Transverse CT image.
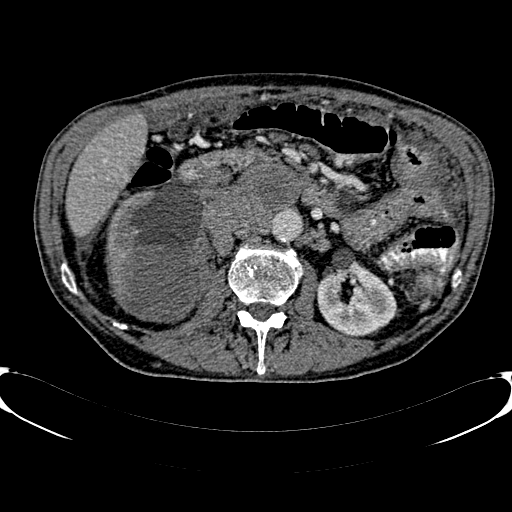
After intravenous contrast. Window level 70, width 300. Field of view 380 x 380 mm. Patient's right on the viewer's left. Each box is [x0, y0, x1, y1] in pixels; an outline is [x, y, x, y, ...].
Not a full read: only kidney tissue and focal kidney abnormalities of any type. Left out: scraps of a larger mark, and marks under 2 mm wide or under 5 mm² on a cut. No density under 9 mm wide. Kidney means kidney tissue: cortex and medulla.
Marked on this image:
Right kidney tissue: in two parts, outline [141, 192, 155, 193, 152, 201, 142, 209, 126, 227, 128, 232, 132, 236, 133, 243, 136, 246, 142, 248, 134, 253, 126, 264, 122, 281, 122, 294, 124, 303, 122, 304, 115, 294, 108, 271, 108, 229, 110, 221, 117, 207, 125, 199] and [195, 231, 210, 255]. Left kidney tissue: outline [355, 259, 363, 268, 372, 272, 388, 286, 397, 303, 397, 312, 391, 322, 374, 333, 358, 336, 341, 333, 331, 327, 323, 317, 318, 305, 318, 288, 322, 280, 325, 279, 327, 276, 333, 274, 335, 272, 335, 268, 349, 268].
73 x 60 mm focal lesion of the right kidney, outline [200, 245, 204, 247, 209, 259, 208, 281, 202, 297, 186, 315, 178, 321, 164, 323, 148, 319, 141, 319, 129, 312, 123, 302, 122, 280, 126, 263, 133, 253, 143, 248, 164, 247, 188, 250]; average density 30 HU, darker than the nearby kidney tissue (about 60 HU). The left kidney has a focal lesion of 18 x 16 mm, anterior part, at [331, 246, 357, 270]; average density 15 HU, near water density.